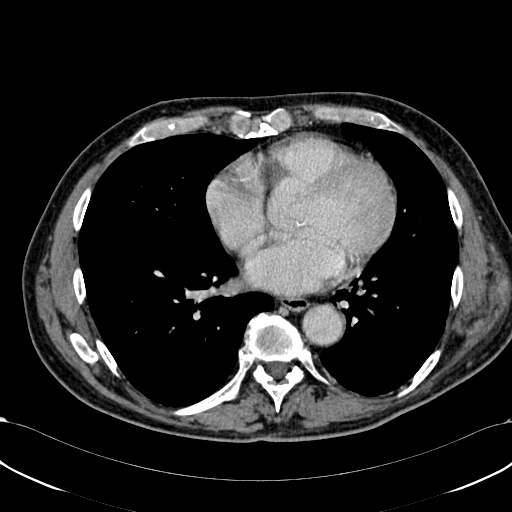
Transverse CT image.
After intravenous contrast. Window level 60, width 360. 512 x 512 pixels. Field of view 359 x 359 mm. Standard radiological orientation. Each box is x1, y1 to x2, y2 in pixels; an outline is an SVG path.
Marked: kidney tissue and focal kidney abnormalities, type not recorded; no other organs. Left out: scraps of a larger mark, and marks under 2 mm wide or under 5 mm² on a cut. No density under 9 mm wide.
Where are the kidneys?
This slice is about 12 cm above the level of the kidneys and shows no kidney.
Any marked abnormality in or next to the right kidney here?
No.
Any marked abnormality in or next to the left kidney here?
No.